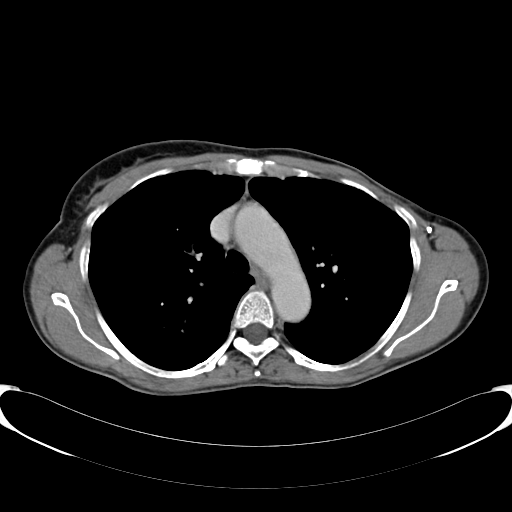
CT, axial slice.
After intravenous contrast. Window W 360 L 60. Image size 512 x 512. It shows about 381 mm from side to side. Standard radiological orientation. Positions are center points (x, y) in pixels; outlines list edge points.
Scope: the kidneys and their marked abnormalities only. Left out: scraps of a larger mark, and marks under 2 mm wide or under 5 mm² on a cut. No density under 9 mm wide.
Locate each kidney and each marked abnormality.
This slice is about 17 cm above the level of the kidneys and shows no kidney.